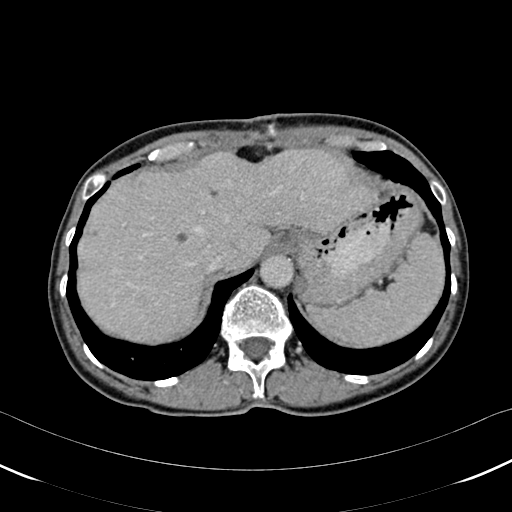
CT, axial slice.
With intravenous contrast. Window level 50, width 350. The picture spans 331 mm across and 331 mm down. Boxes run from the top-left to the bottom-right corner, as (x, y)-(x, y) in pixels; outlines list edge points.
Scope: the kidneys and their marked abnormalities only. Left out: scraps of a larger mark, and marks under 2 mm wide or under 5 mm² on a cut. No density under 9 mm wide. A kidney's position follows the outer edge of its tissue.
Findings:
This slice is less than 3 cm above the level of the kidneys and shows no kidney.